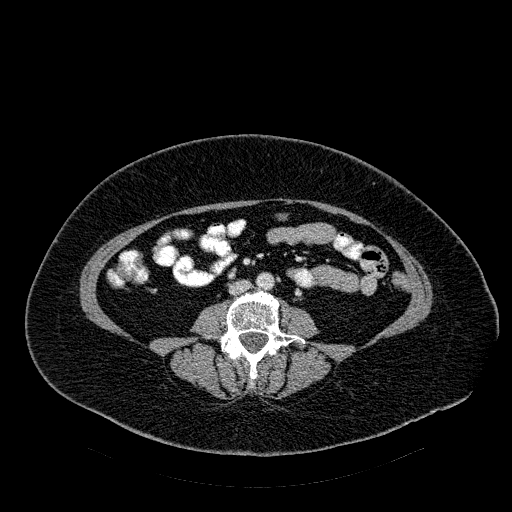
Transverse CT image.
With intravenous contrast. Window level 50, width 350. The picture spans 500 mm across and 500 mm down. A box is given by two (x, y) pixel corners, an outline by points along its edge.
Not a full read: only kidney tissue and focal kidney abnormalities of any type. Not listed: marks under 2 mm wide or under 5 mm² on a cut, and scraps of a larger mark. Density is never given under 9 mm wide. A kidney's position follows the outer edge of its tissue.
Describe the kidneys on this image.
The slice lies below the level of the kidneys, by less than 3 cm; no kidney tissue is cut.